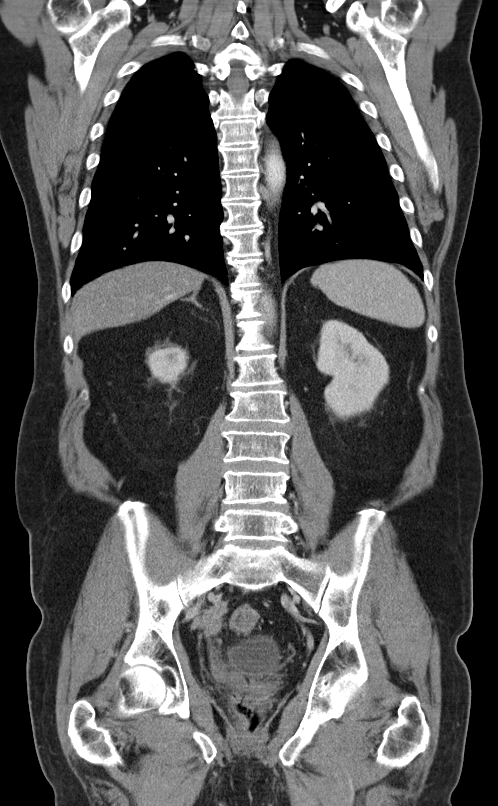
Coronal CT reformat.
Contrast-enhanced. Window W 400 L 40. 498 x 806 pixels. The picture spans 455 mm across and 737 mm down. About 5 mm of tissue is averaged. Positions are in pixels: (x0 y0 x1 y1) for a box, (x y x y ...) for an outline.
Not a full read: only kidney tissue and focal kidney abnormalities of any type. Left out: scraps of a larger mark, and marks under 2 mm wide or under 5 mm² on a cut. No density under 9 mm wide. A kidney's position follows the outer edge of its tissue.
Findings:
Right kidney (146 345 190 385). Left kidney tissue: (315 317 392 421).
No focal abnormality is marked in either kidney on this image.